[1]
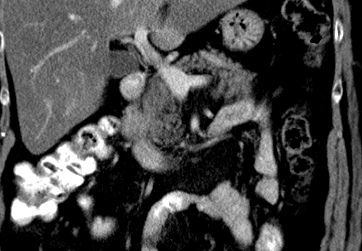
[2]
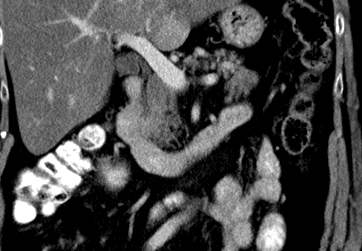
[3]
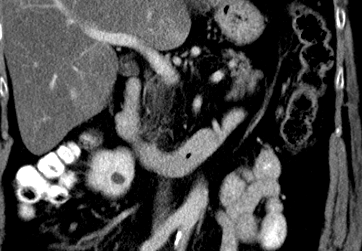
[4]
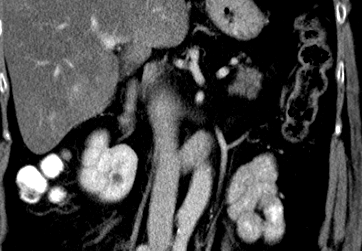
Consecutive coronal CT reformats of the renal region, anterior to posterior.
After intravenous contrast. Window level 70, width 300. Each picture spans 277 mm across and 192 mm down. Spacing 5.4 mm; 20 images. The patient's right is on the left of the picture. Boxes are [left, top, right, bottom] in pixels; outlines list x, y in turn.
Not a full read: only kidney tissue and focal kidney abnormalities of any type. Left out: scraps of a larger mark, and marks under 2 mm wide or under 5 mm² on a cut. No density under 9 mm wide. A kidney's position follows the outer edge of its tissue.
The right kidney comes into view on image 2. On image 2, right kidney [99, 161, 129, 191]. 1.1 x 0.9 cm abnormality of the right kidney, anteromedial lower pole, on images 3 to 4, widest on image 3 at [110, 171, 126, 185].
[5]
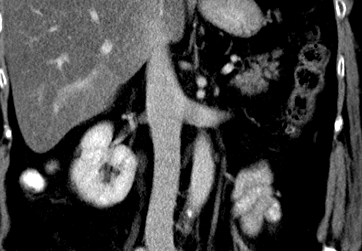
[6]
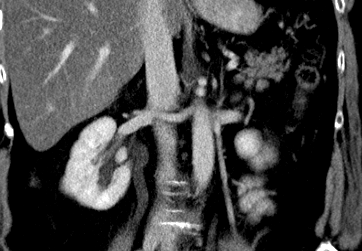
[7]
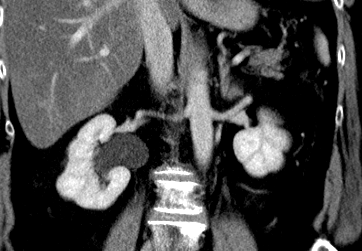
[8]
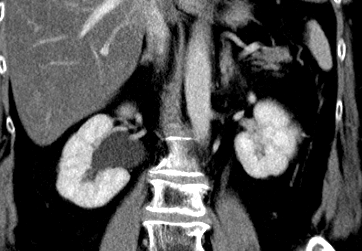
Left kidney: first seen on image 6. Image 6: left kidney [233, 128, 277, 170].
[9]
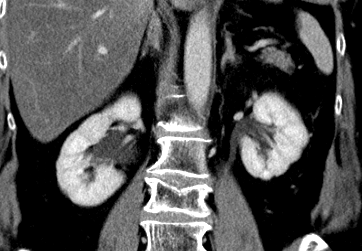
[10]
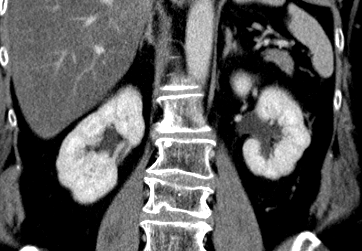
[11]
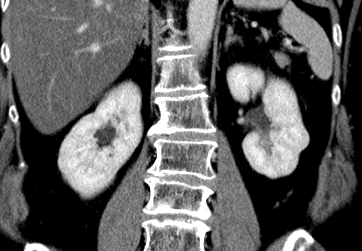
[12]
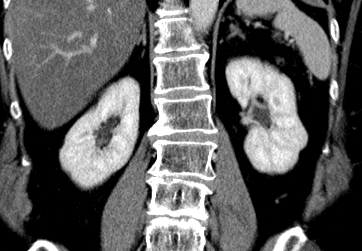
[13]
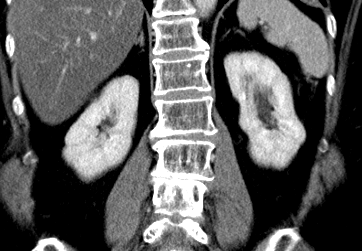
Image 13: right kidney [60, 74, 141, 181] and left kidney [222, 50, 308, 169]. No abnormality is marked on images 9 to 13.
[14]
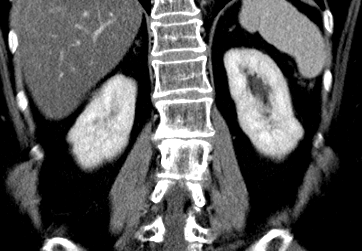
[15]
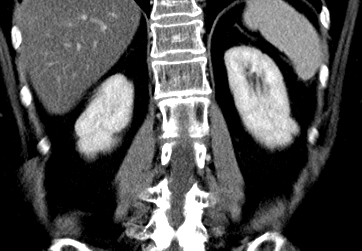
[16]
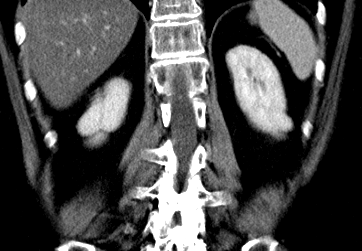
Image 14: right kidney [66, 72, 138, 171] and left kidney [222, 46, 305, 159]. No abnormality is marked on images 14 to 16.
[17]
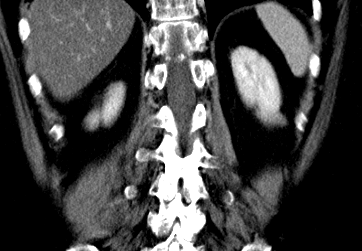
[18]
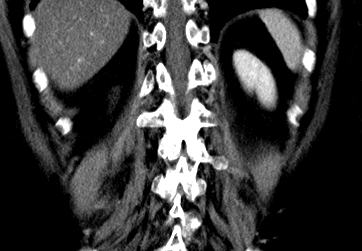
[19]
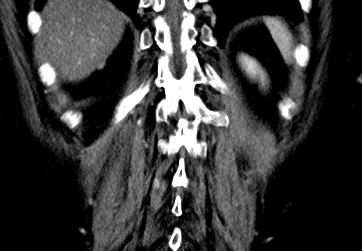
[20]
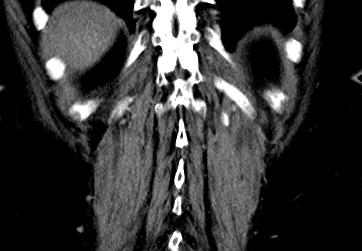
No abnormality is marked on images 17 to 20. The right kidney ends on image 17. Left kidney: last seen on image 19.
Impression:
The right kidney measures about 11.5 cm from pole to pole (tissue volume about 170 mL), with one marked abnormality.
The left kidney measures about 11.5 cm from pole to pole (tissue volume about 140 mL), with no marked abnormalities.